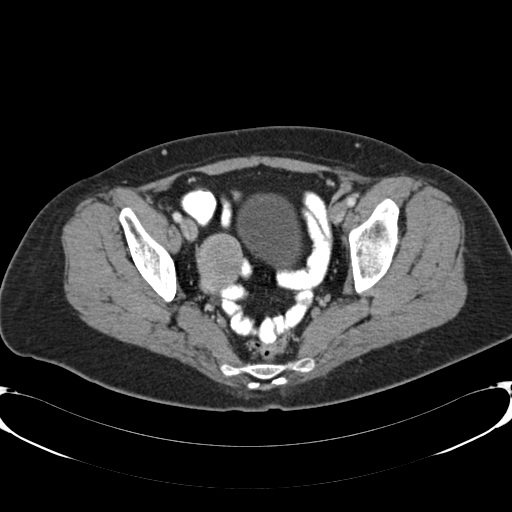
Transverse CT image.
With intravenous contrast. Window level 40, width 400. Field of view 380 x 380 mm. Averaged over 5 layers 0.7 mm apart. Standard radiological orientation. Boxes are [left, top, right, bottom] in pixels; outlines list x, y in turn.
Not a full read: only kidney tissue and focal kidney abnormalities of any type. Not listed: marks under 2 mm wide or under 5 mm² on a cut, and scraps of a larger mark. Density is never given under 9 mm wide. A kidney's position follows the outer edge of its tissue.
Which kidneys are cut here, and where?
The slice lies below the level of the kidney, by roughly 11 cm; no kidney tissue is cut.
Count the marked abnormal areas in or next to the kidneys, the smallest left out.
None.